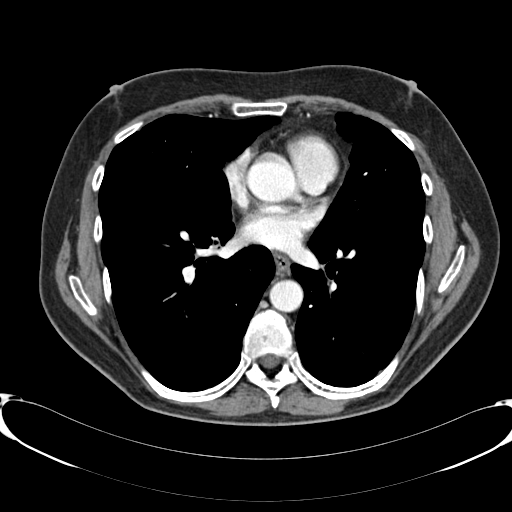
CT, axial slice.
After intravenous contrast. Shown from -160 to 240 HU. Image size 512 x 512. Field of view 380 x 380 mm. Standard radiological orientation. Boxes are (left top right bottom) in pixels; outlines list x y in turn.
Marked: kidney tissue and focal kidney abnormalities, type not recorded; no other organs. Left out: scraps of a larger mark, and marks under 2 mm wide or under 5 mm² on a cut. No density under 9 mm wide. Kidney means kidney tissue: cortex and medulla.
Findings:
No kidney is on this slice, which lies roughly 15 cm above the level of the kidneys.